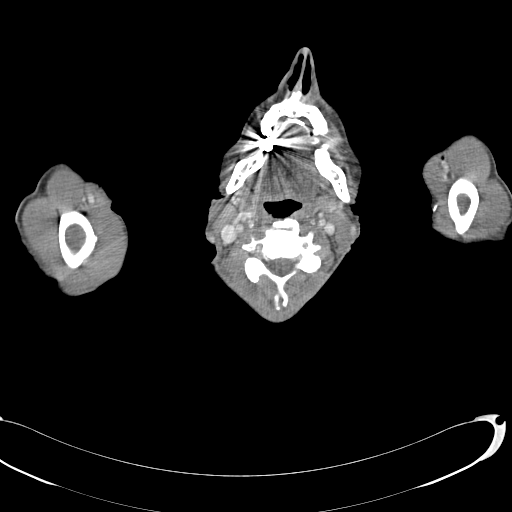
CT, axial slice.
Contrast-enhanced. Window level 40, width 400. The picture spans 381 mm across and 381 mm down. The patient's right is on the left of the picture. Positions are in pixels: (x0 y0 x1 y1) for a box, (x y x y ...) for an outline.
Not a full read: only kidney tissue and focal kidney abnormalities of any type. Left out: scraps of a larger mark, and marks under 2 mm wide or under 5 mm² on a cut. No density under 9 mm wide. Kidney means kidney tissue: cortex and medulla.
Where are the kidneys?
The slice lies above the level of the kidney, by about 39 cm; no kidney tissue is cut.
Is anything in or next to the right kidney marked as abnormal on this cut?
No.
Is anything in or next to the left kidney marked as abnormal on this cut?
No.